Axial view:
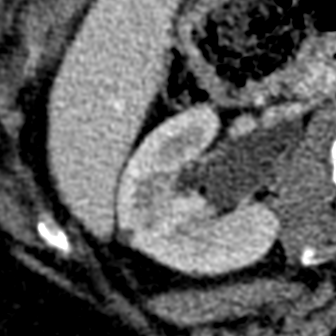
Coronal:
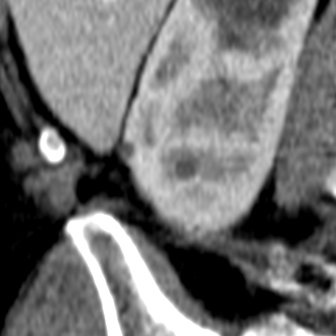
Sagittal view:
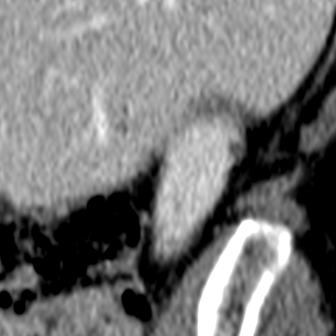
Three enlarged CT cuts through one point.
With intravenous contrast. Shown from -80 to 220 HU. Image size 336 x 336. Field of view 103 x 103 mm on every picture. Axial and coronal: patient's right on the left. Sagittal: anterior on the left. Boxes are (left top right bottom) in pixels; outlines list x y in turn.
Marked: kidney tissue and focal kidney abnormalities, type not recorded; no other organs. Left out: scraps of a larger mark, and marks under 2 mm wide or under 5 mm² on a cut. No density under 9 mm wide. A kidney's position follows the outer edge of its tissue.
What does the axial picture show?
Right kidney tissue: outline (194 107 215 108 221 121 221 127 212 146 207 148 206 152 193 168 186 169 182 173 182 190 186 194 197 194 203 200 211 200 223 214 227 211 235 211 239 208 250 208 252 203 262 203 265 208 273 211 280 220 280 230 274 241 274 246 253 267 248 267 245 270 222 273 217 276 191 276 180 273 177 270 168 270 165 267 160 267 155 259 140 253 134 247 131 240 134 236 133 229 124 228 117 213 117 189 120 185 120 178 125 168 131 164 131 159 142 145 142 142 146 138 149 138 165 119 177 115 182 110 191 110), at the level of its mid portion.
- Focal abnormality of the right kidney, lateral part, 6 x 5 mm, at (115 226 136 247).
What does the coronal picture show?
Right kidney tissue: outline (179 0 203 0 222 16 221 22 224 25 233 29 272 29 284 17 293 0 315 0 313 20 300 57 294 91 286 106 285 122 273 165 266 175 252 208 231 229 224 231 216 239 204 245 197 245 183 239 162 220 154 206 145 198 139 189 133 170 126 165 126 159 133 155 135 145 123 141 126 119 138 95 154 45) (partly outside the picture).
The right kidney has a focal abnormality of 6 x 5 mm, lateral part, at (115 140 137 159).
Right renal focal abnormality, at (201 0 295 31); cut off by the picture's edge.
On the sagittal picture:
Right kidney tissue: outline (228 113 233 114 243 128 244 140 229 145 229 154 236 158 237 163 227 175 227 188 222 193 210 215 188 243 187 248 169 259 160 258 155 250 155 204 162 169 166 165 167 140 183 124 192 123 206 114).
Focal abnormality of the right kidney, posterior part, 7 x 6 mm, at (225 140 249 160).
Axial (115 226 136 247), coronal (115 140 137 159) and sagittal (225 140 249 160) show the same focal abnormality: right kidney, posterolateral part, at the junction of the lower pole and mid portion, 6 x 6 x 5 mm (transverse x AP x craniocaudal).